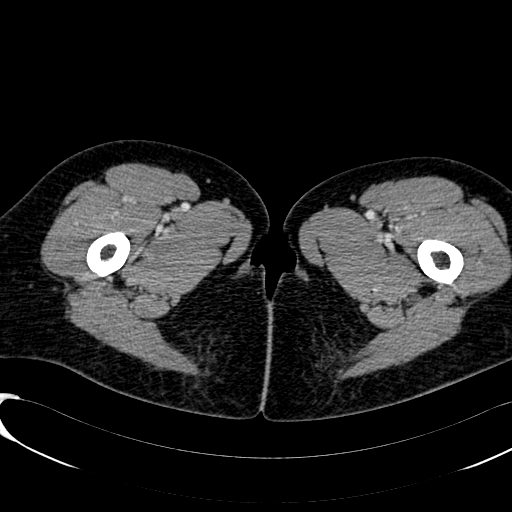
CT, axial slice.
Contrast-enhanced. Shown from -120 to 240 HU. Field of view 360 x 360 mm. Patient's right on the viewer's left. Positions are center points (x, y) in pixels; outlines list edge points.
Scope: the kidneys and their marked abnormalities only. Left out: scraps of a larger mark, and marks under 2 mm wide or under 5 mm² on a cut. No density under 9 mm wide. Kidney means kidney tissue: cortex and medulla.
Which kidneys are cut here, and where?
This slice is roughly 26 cm below the level of the kidneys and shows no kidney.
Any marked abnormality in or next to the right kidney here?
No.
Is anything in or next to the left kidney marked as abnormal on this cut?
No.